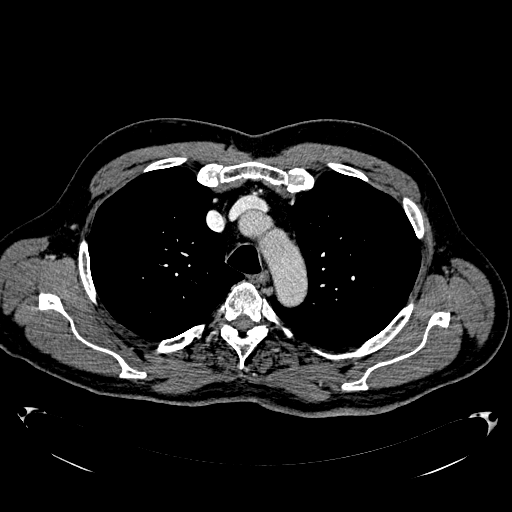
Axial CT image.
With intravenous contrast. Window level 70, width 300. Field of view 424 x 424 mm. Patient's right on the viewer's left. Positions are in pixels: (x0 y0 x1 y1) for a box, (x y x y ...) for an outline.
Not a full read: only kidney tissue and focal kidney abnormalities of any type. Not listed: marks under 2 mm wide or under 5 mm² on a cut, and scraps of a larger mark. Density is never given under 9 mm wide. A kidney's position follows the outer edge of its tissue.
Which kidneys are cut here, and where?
The slice lies above the level of the kidney, by roughly 21 cm; no kidney tissue is cut.
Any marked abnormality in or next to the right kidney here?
No.
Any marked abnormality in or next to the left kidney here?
No.